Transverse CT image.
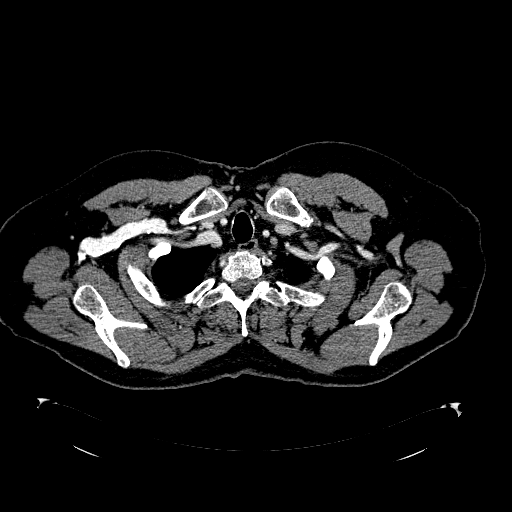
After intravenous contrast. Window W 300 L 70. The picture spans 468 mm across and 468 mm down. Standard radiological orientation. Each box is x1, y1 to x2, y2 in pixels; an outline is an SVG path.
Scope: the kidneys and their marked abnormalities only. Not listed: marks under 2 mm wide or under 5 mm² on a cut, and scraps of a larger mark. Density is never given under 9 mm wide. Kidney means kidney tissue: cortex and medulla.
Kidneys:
This slice is about 25 cm above the level of the kidneys and shows no kidney.